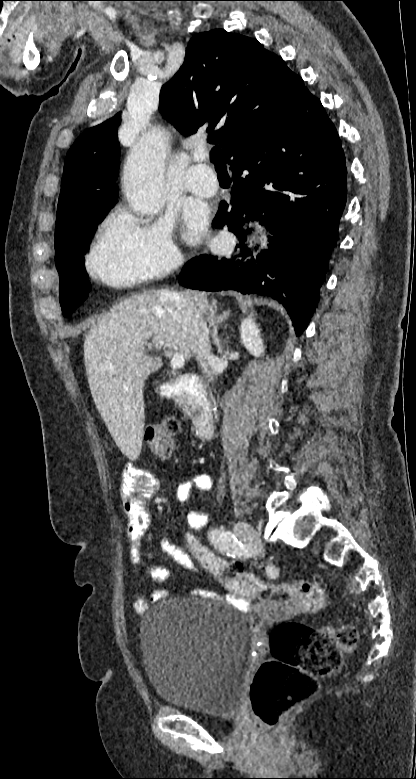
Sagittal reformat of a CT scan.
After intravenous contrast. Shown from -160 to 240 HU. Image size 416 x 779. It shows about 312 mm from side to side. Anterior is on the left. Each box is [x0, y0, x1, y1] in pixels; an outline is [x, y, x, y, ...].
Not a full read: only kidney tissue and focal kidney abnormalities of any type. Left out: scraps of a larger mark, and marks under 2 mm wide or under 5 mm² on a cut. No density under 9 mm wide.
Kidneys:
Right kidney [238, 312, 266, 358].
No focal abnormality is marked in the right kidney on this image.